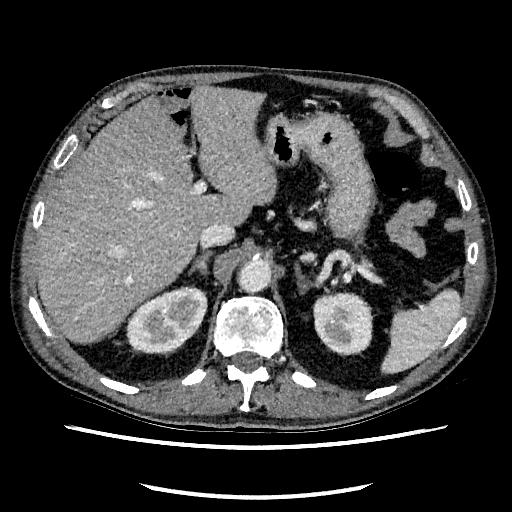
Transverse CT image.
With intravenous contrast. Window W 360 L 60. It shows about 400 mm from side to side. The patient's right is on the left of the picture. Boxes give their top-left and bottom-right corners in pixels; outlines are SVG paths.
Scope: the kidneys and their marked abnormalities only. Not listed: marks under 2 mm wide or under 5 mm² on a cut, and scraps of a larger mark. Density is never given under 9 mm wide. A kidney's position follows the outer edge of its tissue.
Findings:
Right kidney x1=125 y1=286 x2=209 y2=355, at the level of its upper pole. Left kidney tissue: x1=312 y1=291 x2=374 y2=357; the slice crosses its upper pole.
No focal abnormality is marked in either kidney on this image.